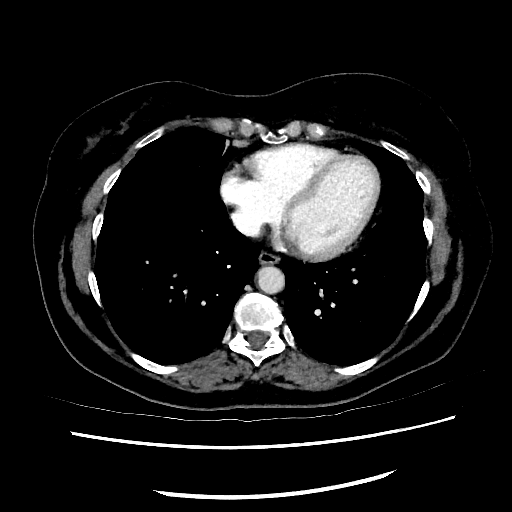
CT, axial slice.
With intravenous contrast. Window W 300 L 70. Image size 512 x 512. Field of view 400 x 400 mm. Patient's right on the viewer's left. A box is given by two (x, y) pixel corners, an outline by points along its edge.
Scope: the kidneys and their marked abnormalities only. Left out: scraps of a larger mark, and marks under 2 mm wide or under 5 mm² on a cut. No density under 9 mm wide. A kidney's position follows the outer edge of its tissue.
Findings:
No kidney is on this slice, which lies roughly 6 cm above the level of the kidneys.